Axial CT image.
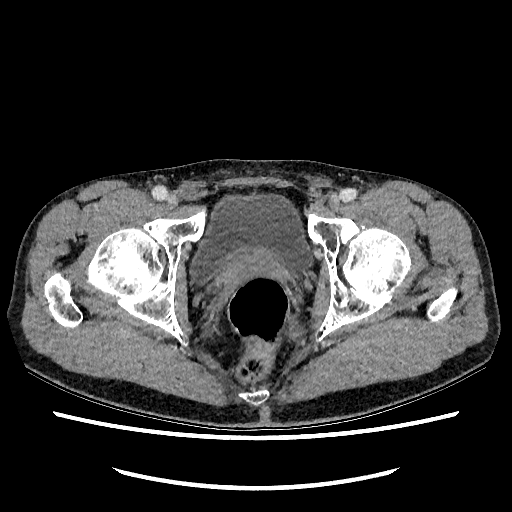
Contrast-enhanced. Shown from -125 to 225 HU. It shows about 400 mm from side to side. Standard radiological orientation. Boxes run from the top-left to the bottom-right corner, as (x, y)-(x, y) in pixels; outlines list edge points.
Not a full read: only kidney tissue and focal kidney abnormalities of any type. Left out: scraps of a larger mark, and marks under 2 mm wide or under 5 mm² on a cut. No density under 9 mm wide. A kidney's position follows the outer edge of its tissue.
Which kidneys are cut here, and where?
This slice is roughly 20 cm below the level of the kidneys and shows no kidney.
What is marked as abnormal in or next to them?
None.